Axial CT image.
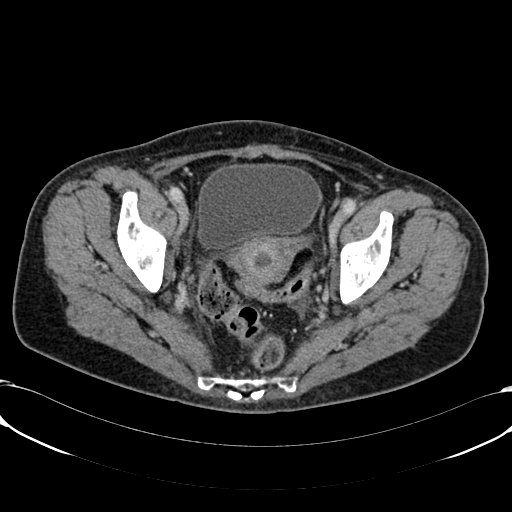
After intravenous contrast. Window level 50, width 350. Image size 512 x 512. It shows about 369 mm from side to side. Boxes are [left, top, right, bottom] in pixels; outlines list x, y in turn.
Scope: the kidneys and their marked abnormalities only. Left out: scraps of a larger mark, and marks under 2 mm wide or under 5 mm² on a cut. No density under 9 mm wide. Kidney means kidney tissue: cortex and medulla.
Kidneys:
No kidney is on this slice, which lies about 12 cm below the level of the kidneys.